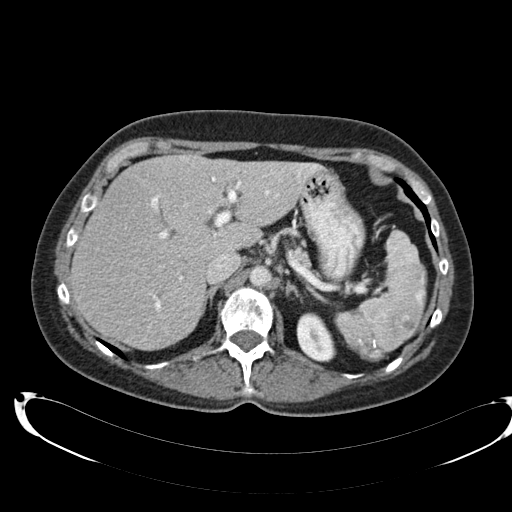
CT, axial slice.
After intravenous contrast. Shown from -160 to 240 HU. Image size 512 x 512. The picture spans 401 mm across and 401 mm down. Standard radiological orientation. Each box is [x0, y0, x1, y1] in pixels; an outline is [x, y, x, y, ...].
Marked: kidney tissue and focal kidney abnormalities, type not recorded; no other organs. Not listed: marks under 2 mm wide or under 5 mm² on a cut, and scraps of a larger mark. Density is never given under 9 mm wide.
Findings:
No right kidney on this image. The left renal parenchyma is at [294, 313, 336, 363], cut through its upper pole.
No focal abnormality is marked in the left kidney on this image.